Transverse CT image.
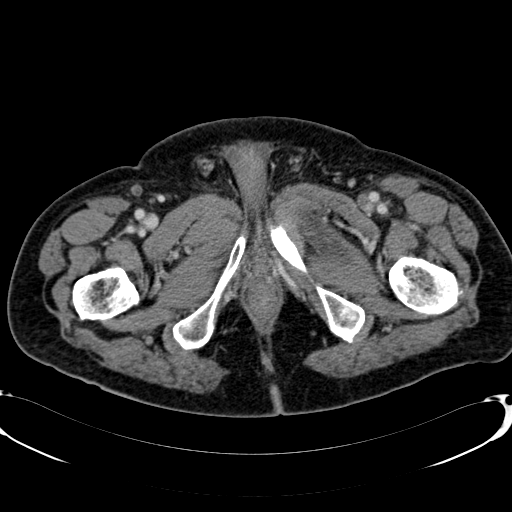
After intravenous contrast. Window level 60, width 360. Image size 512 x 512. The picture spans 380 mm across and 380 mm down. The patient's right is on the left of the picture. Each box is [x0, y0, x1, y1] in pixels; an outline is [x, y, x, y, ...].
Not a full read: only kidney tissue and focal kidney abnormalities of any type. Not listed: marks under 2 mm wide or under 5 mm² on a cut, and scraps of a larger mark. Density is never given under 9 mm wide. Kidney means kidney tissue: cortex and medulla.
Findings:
No kidney is on this slice, which lies about 22 cm below the level of the kidneys.